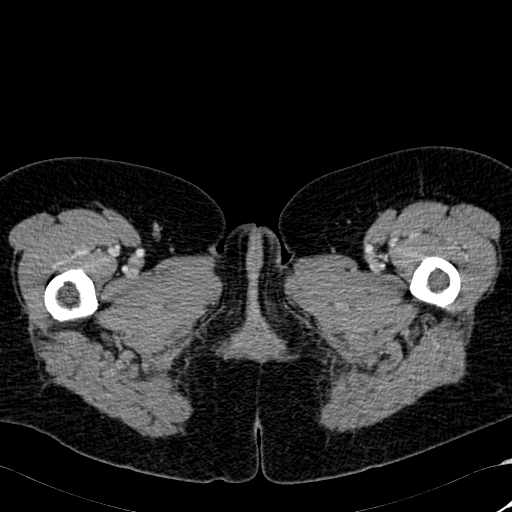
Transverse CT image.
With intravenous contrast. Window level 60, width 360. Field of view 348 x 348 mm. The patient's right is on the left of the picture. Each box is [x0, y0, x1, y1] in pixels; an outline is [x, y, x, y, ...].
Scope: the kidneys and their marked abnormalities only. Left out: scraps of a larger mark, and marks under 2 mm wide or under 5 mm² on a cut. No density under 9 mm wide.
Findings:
This slice is about 21 cm below the level of the kidneys and shows no kidney.